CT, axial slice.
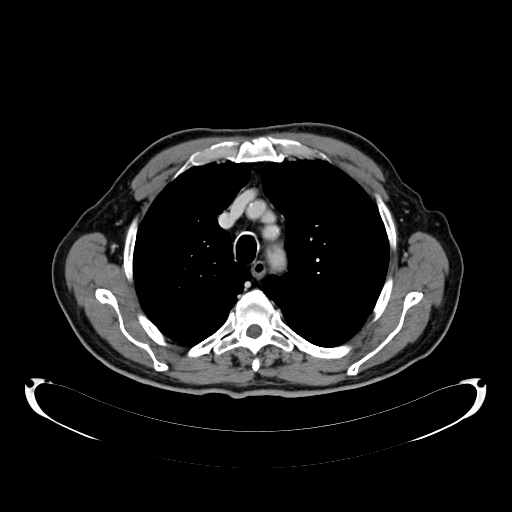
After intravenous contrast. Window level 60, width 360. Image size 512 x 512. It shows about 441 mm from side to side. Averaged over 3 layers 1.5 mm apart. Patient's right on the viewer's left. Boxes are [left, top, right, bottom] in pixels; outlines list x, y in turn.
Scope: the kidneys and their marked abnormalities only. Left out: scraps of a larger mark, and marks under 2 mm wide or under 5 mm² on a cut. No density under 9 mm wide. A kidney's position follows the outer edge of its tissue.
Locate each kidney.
The slice lies above the level of the kidneys, by about 21 cm; no kidney tissue is cut.
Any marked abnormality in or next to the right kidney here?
No.
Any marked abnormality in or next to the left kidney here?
No.